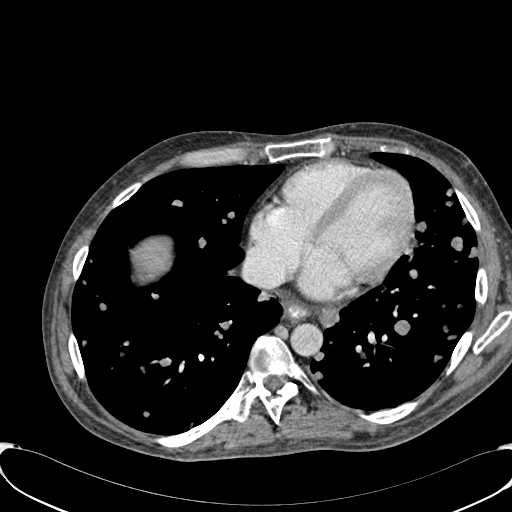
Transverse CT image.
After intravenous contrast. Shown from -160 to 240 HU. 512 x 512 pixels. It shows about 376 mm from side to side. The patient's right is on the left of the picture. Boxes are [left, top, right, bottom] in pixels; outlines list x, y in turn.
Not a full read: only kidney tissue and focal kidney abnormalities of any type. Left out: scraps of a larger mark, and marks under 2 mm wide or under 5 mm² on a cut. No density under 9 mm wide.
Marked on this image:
The slice lies above the level of the kidneys, by about 9 cm; no kidney tissue is cut.